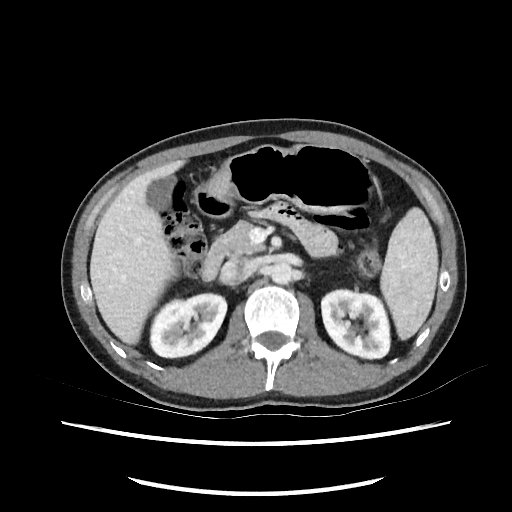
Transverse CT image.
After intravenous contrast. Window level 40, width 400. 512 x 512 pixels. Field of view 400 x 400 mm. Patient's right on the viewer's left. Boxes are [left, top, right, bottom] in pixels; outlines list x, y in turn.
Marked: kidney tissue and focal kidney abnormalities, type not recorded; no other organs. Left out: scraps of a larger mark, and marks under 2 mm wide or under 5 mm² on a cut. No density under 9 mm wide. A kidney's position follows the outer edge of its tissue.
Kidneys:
The right renal parenchyma is at [149, 292, 229, 360], cut through its upper pole. Left kidney tissue: [319, 287, 392, 361].
No lesion is recorded in either kidney on this cut.